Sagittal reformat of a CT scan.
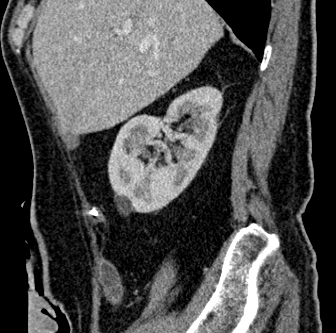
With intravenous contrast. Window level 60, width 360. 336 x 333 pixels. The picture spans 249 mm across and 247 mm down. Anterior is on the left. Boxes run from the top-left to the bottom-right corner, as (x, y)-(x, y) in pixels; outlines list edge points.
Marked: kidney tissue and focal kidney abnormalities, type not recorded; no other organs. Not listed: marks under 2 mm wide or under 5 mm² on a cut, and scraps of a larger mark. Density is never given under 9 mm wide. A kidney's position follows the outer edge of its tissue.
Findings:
Right kidney tissue: outline (205, 86) (212, 86) (222, 94) (223, 105) (218, 114) (216, 136) (214, 138) (213, 146) (208, 152) (208, 155) (202, 166) (198, 170) (197, 174) (190, 184) (186, 187) (186, 189) (166, 206) (155, 212) (136, 212) (132, 207) (131, 202) (125, 195) (115, 196) (115, 190) (109, 179) (109, 160) (111, 158) (112, 150) (115, 145) (117, 135) (120, 129) (128, 120) (138, 115) (154, 115) (162, 119) (163, 128) (152, 139) (151, 143) (146, 148) (146, 155) (141, 156) (139, 158) (146, 165) (152, 162) (157, 165) (165, 165) (167, 163) (167, 158) (175, 158) (175, 153) (183, 145) (183, 136) (193, 128) (192, 122) (188, 115) (183, 115) (176, 120) (170, 120) (167, 115) (167, 111) (171, 103) (179, 96) (191, 89).
18 by 14 mm focal abnormality of the right kidney, anterior lower pole, outline (117, 195) (120, 196) (126, 195) (131, 201) (132, 206) (135, 209) (135, 212) (129, 216) (119, 215) (114, 204) (114, 197); average density 10 HU, near water density. Focal abnormality of the right kidney, anterior part, 6 by 4 mm, at (124, 147)-(132, 156).
Summary: two marked focal abnormalities; the largest, on the right, measures 18 by 14 mm.